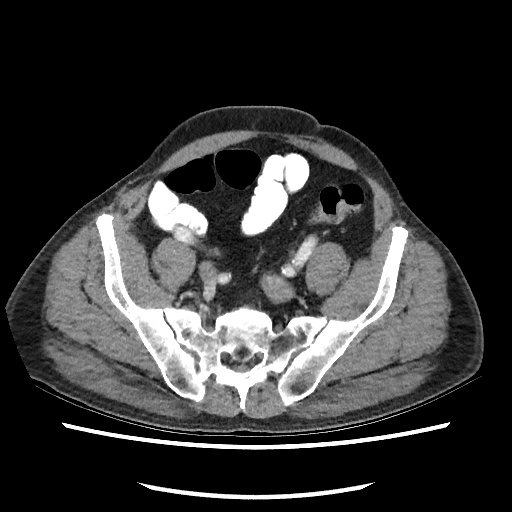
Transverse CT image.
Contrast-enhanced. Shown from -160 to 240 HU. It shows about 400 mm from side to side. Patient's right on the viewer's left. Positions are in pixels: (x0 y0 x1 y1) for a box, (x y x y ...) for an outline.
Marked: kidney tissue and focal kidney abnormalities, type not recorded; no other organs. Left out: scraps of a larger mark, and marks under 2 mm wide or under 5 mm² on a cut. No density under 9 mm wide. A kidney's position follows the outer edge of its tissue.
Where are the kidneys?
This slice is roughly 10 cm below the level of the kidneys and shows no kidney.
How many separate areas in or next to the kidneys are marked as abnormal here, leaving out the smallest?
None.